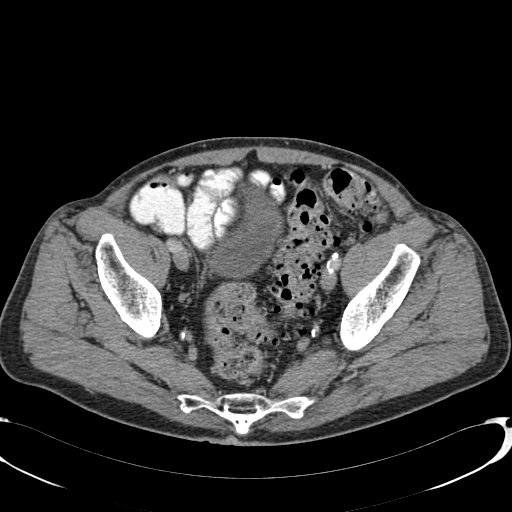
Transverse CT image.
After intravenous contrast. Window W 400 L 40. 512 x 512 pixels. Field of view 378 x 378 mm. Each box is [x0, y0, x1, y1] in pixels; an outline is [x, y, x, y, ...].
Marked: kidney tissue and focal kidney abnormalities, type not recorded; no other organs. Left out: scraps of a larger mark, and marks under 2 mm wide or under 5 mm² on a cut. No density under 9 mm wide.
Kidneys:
The slice lies below the level of the kidneys, by about 9 cm; no kidney tissue is cut.